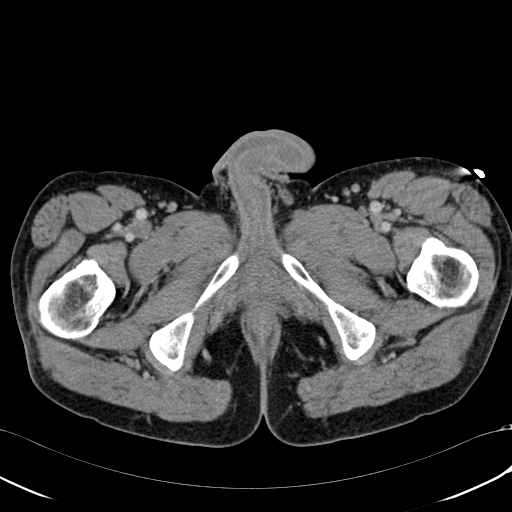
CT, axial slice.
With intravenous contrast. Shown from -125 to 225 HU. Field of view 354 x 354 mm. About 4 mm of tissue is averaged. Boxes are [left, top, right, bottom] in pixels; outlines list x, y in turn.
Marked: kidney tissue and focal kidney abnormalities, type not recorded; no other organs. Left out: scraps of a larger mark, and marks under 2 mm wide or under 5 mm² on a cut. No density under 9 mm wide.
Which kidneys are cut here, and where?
No kidney is on this slice, which lies about 22 cm below the level of the kidneys.
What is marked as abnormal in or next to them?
None.